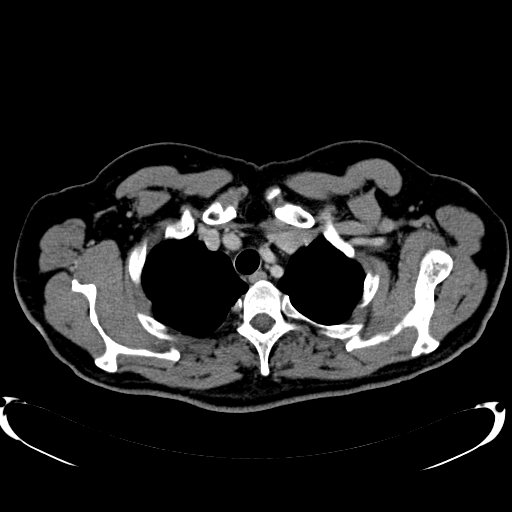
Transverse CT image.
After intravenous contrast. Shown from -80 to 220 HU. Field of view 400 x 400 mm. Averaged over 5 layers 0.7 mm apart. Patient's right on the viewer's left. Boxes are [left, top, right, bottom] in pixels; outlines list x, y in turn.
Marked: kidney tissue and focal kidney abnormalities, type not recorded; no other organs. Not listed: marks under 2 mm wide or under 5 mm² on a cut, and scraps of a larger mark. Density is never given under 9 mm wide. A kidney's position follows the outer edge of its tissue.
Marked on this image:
This slice is roughly 21 cm above the level of the kidneys and shows no kidney.